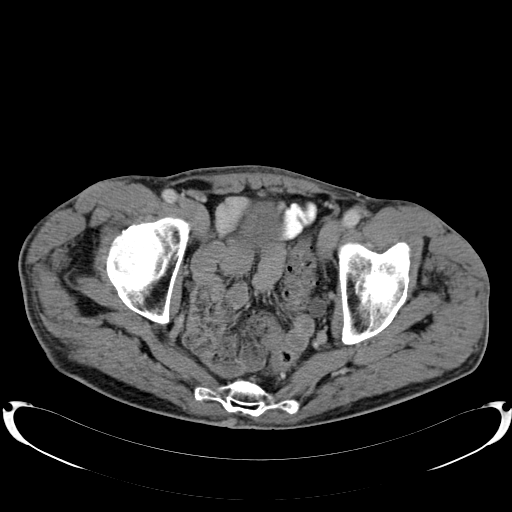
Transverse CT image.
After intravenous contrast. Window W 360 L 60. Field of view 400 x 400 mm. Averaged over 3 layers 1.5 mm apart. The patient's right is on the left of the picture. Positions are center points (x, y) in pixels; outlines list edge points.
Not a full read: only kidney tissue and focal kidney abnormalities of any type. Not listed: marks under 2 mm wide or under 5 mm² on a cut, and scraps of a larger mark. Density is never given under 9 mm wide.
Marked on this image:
This slice is about 12 cm below the level of the kidneys and shows no kidney.